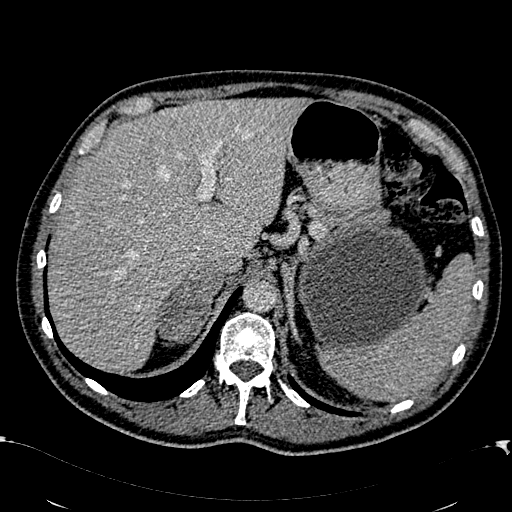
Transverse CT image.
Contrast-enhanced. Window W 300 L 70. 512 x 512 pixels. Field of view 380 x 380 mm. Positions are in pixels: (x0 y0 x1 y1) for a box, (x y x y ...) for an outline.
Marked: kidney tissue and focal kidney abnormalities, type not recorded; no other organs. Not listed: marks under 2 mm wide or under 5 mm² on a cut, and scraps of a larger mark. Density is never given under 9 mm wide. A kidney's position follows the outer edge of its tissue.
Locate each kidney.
No right kidney on this image. On the left, this cut meets only the lesion; it joins the kidney tissue on other slices.
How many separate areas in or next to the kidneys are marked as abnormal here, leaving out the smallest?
One.
- 99 x 87 mm lesion of the left kidney, outline (354 222 370 222 381 224 401 231 413 244 423 261 425 272 424 289 414 311 399 326 393 330 383 335 359 342 325 341 320 337 313 326 303 304 301 298 302 273 316 245 327 232 338 225); mean about 15 HU.